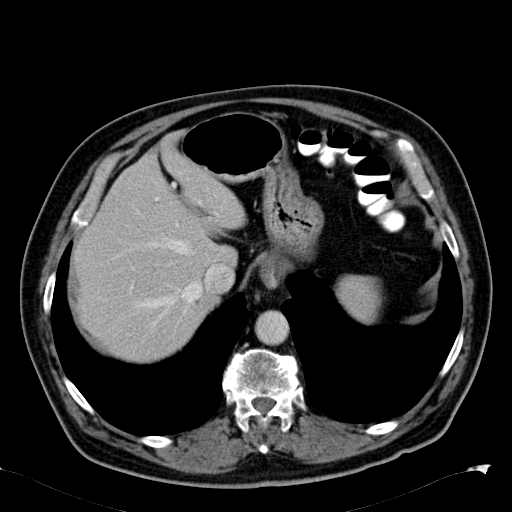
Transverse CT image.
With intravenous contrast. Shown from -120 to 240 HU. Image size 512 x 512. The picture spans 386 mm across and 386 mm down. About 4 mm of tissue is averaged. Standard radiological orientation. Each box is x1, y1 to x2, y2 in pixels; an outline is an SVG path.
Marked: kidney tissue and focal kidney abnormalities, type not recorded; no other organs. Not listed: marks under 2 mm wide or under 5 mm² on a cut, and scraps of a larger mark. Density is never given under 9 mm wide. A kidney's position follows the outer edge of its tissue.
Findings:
The slice lies above the level of the kidney, by about 6 cm; no kidney tissue is cut.